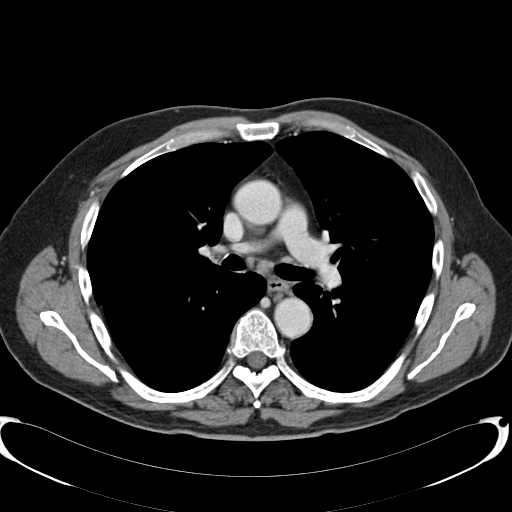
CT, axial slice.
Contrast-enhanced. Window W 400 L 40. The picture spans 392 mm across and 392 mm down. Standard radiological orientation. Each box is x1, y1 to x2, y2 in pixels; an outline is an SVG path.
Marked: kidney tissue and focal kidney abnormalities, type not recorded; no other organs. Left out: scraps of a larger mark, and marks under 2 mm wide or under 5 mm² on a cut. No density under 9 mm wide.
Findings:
The slice lies above the level of the kidneys, by roughly 16 cm; no kidney tissue is cut.